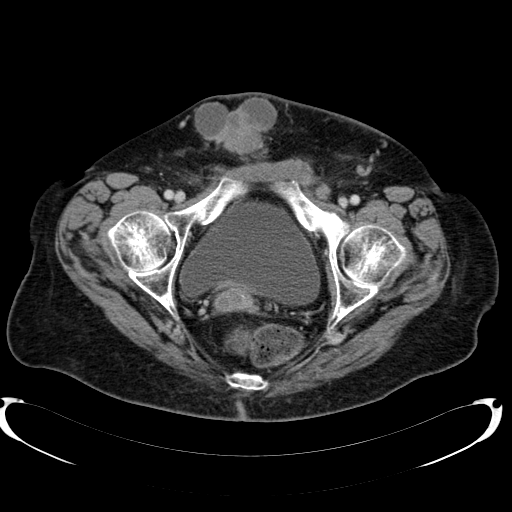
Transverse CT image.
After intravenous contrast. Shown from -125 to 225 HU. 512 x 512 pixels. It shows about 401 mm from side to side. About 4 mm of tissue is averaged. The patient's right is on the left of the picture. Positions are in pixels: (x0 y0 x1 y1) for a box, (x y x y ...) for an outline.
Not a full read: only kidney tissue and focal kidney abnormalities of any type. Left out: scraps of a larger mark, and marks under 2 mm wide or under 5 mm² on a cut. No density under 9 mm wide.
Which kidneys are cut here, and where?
No kidney is on this slice, which lies roughly 14 cm below the level of the kidneys.
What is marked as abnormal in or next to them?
None.